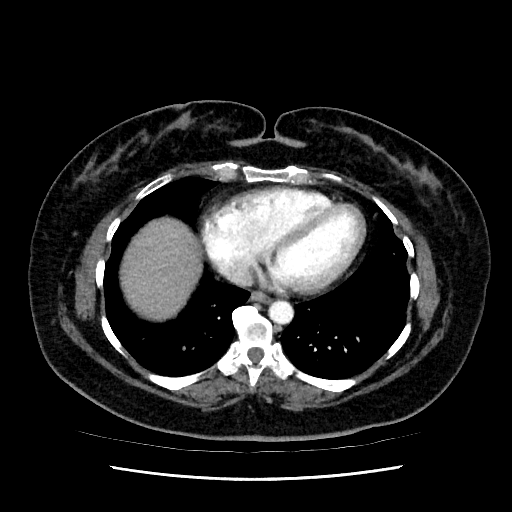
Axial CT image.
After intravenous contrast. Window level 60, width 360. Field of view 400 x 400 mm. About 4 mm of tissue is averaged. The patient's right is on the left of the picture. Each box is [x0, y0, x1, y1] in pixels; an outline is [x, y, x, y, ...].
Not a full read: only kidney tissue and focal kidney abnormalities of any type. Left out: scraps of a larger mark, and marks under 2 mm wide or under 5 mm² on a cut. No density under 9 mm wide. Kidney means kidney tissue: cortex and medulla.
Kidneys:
The slice lies above the level of the kidneys, by roughly 7 cm; no kidney tissue is cut.